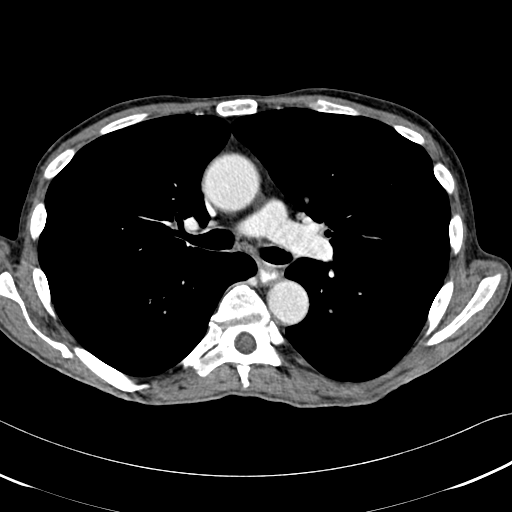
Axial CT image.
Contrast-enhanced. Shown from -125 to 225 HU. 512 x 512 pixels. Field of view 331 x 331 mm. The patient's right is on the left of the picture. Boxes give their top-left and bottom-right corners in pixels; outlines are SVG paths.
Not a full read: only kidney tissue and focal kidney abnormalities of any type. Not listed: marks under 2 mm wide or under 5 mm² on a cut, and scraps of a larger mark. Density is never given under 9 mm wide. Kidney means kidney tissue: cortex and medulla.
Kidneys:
The slice lies above the level of the kidneys, by roughly 13 cm; no kidney tissue is cut.